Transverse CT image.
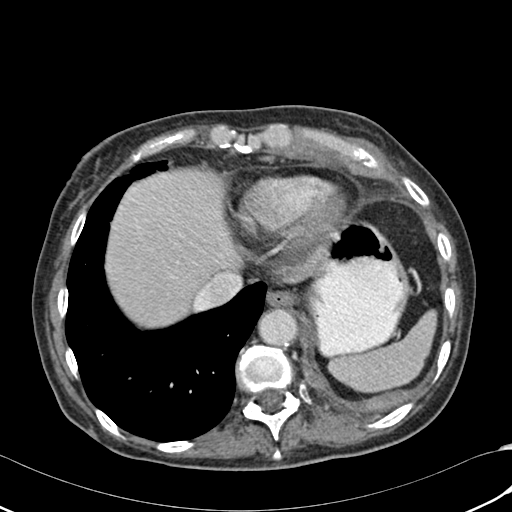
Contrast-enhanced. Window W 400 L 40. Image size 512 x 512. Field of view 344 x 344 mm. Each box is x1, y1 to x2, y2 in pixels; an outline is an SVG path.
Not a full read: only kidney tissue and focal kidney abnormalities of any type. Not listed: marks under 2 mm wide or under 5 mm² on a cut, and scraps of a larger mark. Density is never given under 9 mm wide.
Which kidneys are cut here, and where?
This slice is roughly 4 cm above the level of the kidneys and shows no kidney.
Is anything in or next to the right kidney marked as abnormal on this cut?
No.
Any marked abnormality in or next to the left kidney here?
No.